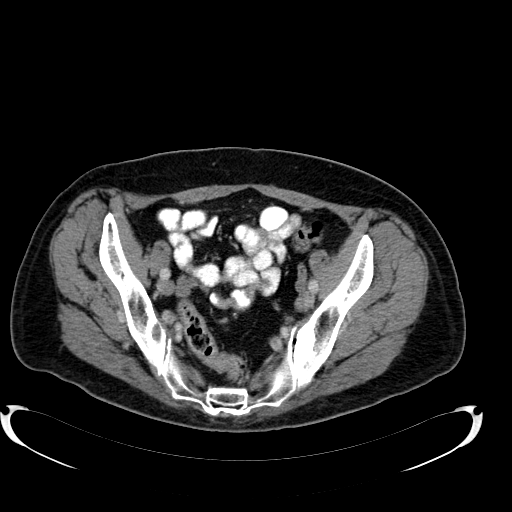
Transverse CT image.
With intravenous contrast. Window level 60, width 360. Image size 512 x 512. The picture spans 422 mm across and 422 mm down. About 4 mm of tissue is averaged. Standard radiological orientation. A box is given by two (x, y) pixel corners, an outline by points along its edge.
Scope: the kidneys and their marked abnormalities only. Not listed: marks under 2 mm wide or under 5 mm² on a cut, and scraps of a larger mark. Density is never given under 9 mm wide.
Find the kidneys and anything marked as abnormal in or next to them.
The slice lies below the level of the kidneys, by about 12 cm; no kidney tissue is cut.